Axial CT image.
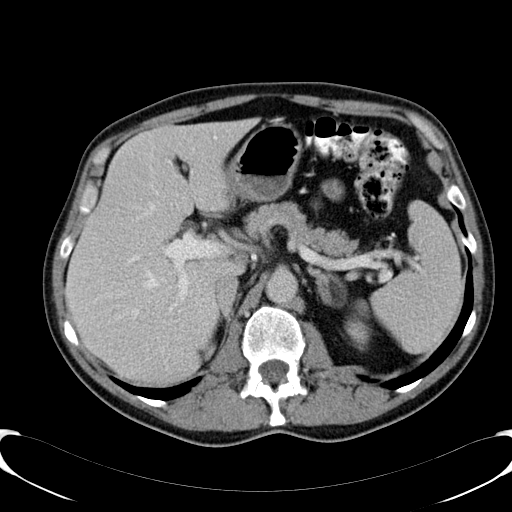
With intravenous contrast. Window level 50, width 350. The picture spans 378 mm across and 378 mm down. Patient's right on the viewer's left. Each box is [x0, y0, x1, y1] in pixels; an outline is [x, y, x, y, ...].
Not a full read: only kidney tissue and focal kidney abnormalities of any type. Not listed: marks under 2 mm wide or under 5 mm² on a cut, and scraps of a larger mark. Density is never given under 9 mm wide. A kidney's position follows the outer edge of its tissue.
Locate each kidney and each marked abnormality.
The right kidney is not seen on this cut. Left kidney tissue: [346, 320, 371, 349], at the level of its upper pole.
No abnormality is recorded in the left kidney on this cut.